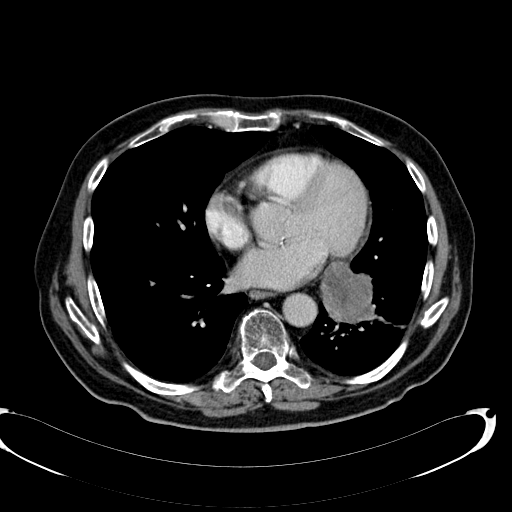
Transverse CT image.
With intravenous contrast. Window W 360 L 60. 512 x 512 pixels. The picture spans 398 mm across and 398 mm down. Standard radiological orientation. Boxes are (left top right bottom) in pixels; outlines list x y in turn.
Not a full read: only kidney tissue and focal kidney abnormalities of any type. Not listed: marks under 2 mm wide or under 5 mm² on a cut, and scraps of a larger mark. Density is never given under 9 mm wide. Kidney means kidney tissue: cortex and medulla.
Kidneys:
This slice is about 11 cm above the level of the kidneys and shows no kidney.